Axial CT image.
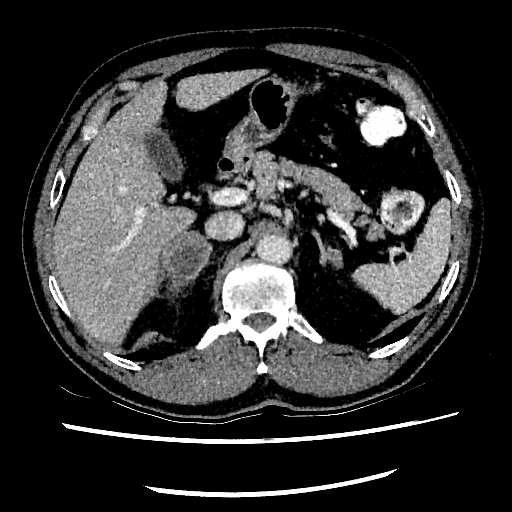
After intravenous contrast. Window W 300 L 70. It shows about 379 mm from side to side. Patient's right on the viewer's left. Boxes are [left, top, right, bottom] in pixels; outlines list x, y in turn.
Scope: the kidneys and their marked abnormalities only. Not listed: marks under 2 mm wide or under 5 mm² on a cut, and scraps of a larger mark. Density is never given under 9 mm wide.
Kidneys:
No right kidney tissue is outlined on this cut, only the mass. The left kidney ends at about this level.
45 x 34 mm mass next to the right kidney, outline [189, 231, 199, 232, 209, 242, 209, 254, 207, 263, 202, 273, 195, 280, 190, 281, 185, 286, 174, 288, 171, 286, 162, 265, 161, 255, 163, 247, 165, 244, 177, 236]; probably adrenal; average density 50 HU.